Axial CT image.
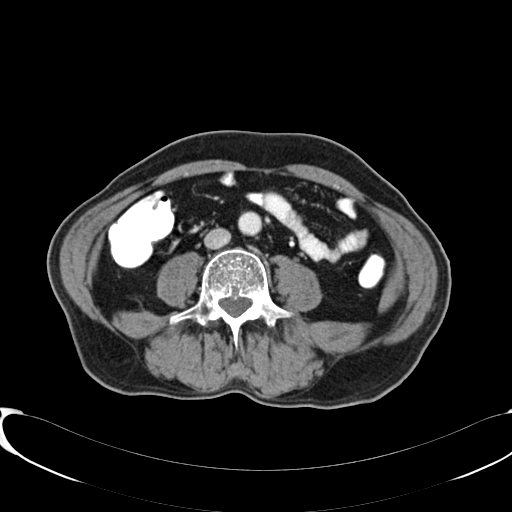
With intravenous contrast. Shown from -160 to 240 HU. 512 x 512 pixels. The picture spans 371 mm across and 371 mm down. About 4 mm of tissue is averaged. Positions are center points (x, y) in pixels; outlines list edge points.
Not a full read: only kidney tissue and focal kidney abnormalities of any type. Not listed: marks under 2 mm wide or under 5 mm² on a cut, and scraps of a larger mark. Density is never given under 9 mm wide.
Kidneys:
This slice is about 3 cm below the level of the kidneys and shows no kidney.